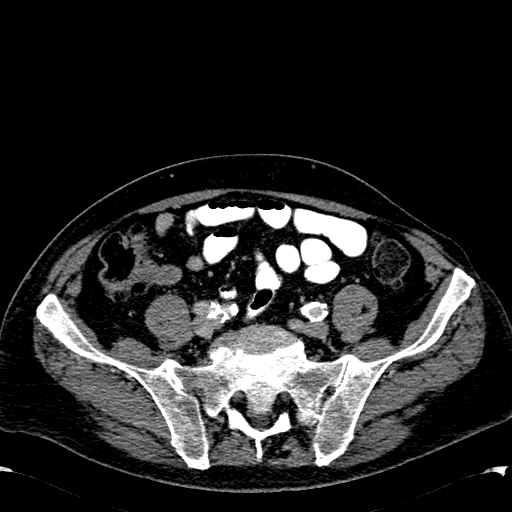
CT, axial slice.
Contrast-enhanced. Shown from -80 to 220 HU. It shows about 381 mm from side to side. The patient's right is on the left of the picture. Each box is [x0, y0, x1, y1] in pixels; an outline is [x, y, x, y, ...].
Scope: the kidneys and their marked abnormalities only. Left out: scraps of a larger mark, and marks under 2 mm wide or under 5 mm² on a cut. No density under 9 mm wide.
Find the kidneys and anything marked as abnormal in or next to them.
No kidney is on this slice, which lies about 8 cm below the level of the kidneys.